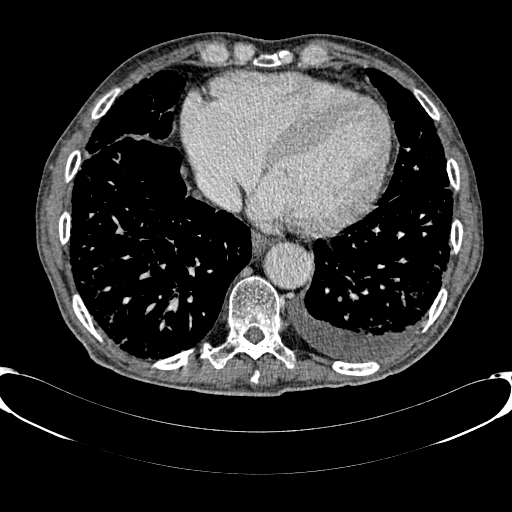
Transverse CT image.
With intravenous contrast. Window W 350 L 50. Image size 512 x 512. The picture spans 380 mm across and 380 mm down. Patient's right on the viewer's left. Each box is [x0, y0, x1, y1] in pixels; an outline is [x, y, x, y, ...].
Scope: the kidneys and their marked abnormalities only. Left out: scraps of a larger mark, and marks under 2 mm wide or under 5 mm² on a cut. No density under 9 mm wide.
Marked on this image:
The slice lies above the level of the kidneys, by roughly 6 cm; no kidney tissue is cut.